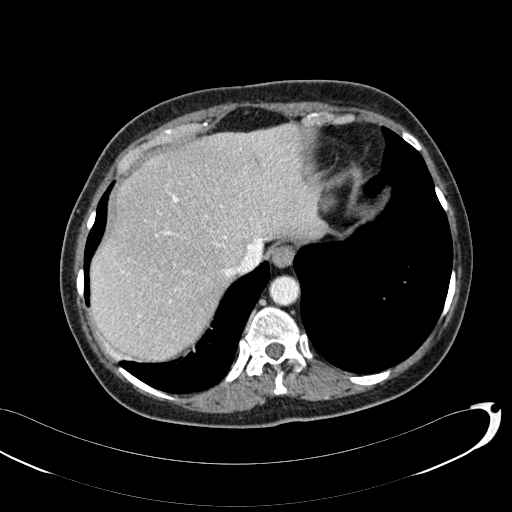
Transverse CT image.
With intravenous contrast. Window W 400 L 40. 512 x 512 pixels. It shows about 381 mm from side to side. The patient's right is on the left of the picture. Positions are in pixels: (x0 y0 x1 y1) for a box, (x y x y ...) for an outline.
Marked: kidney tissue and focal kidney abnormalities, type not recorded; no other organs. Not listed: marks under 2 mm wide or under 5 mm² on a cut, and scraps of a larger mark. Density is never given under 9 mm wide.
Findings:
This slice is about 6 cm above the level of the kidneys and shows no kidney.